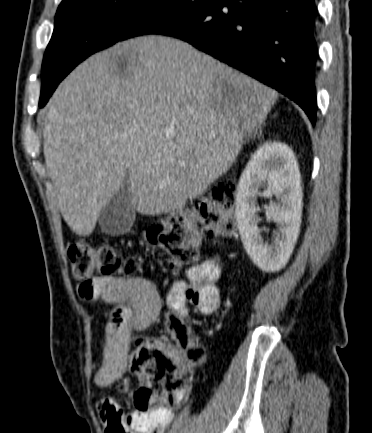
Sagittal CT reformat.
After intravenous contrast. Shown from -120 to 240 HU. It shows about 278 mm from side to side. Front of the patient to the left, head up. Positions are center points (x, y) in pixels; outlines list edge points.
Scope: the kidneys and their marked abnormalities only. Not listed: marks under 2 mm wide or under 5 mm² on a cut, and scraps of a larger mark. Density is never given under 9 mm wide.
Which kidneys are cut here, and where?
Right kidney tissue: outline (264, 142) (284, 142) (290, 146) (297, 162) (302, 184) (303, 209) (300, 231) (298, 236) (298, 243) (295, 246) (295, 249) (288, 263) (280, 271) (276, 273) (264, 273) (253, 263) (247, 253) (237, 224) (236, 203) (238, 198) (238, 184) (242, 172) (245, 169) (257, 146).
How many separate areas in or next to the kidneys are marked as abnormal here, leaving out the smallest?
None.
The right kidney shows no marked focal abnormality here.